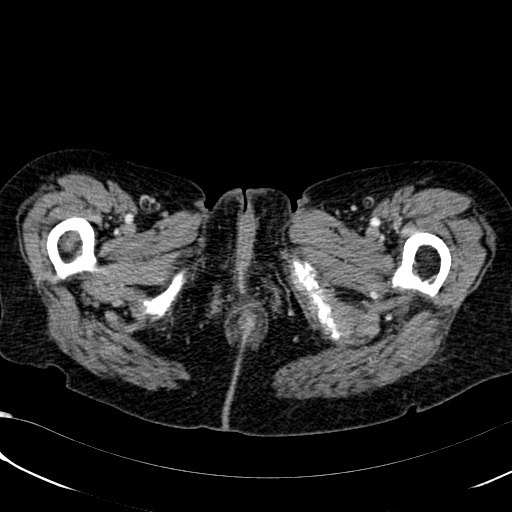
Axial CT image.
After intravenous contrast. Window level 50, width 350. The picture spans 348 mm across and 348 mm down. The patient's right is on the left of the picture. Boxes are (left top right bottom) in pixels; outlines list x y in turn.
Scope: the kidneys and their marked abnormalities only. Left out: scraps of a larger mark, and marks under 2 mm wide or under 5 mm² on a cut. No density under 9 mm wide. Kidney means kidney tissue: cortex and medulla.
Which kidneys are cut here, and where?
This slice is about 22 cm below the level of the kidneys and shows no kidney.
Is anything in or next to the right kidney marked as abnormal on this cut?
No.
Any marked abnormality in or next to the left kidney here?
No.